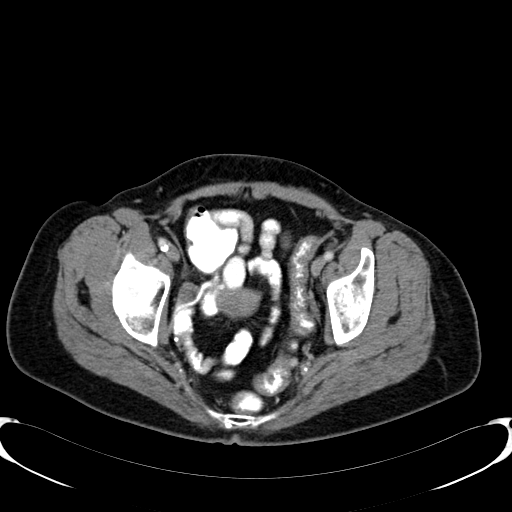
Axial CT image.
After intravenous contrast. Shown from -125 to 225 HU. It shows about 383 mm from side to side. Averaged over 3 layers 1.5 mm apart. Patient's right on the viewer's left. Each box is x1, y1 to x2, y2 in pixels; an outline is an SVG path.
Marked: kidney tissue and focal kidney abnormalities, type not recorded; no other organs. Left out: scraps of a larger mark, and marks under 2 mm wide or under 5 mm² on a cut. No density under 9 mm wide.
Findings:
The slice lies below the level of the kidneys, by about 13 cm; no kidney tissue is cut.